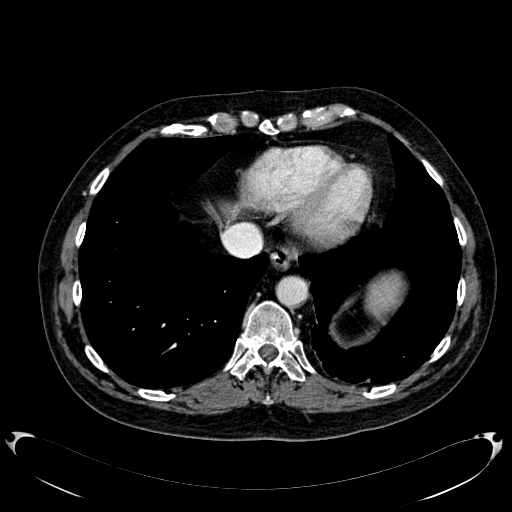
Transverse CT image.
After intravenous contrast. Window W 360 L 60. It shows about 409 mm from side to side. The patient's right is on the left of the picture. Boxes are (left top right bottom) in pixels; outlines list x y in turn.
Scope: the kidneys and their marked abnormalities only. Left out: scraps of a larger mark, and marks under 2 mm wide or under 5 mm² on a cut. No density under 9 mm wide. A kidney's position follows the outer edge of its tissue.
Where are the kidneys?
The slice lies above the level of the kidneys, by roughly 3 cm; no kidney tissue is cut.
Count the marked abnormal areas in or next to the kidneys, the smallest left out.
None.